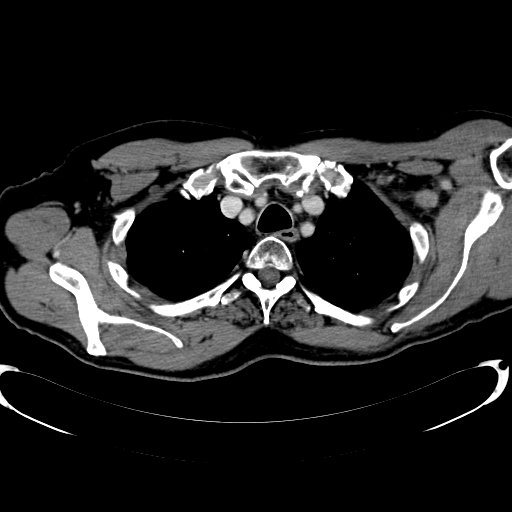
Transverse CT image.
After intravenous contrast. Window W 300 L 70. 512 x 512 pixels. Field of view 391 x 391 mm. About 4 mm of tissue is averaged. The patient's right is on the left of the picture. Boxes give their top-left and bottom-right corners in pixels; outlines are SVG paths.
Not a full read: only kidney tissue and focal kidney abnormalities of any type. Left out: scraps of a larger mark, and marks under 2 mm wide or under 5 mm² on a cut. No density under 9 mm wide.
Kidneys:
The slice lies above the level of the kidneys, by roughly 25 cm; no kidney tissue is cut.